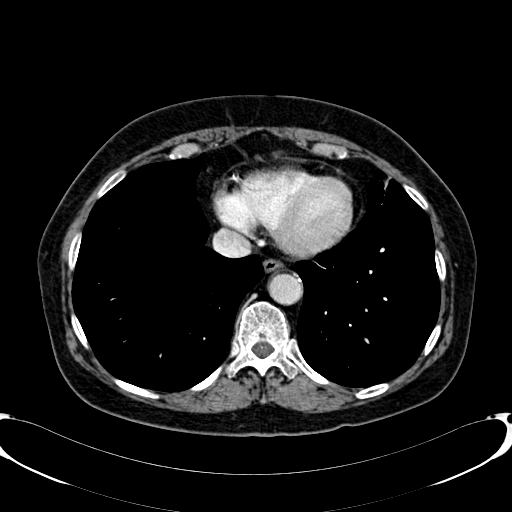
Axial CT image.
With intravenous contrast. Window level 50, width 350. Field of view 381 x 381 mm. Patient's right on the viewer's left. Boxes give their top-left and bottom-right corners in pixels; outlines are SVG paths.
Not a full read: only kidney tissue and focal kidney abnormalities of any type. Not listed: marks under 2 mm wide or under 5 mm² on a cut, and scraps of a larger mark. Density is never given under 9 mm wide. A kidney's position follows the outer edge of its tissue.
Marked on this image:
No kidney is on this slice, which lies about 5 cm above the level of the kidney.